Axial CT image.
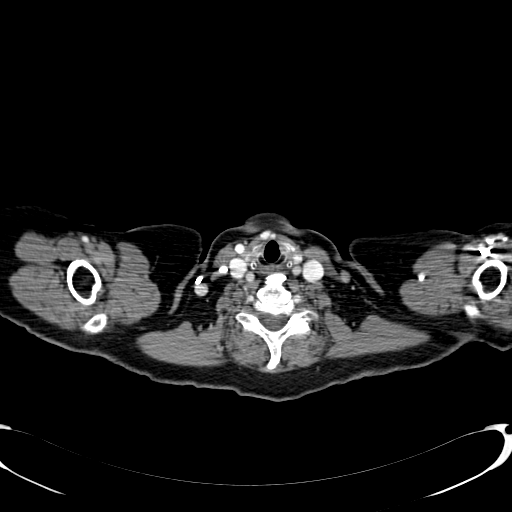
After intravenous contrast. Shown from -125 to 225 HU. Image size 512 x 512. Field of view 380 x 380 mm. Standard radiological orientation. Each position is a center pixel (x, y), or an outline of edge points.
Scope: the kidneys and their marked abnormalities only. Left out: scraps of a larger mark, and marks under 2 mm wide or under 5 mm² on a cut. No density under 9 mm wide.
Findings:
This slice is about 28 cm above the level of the kidneys and shows no kidney.